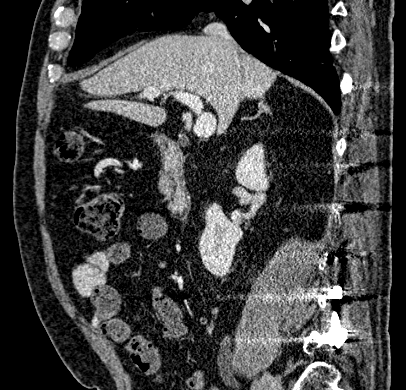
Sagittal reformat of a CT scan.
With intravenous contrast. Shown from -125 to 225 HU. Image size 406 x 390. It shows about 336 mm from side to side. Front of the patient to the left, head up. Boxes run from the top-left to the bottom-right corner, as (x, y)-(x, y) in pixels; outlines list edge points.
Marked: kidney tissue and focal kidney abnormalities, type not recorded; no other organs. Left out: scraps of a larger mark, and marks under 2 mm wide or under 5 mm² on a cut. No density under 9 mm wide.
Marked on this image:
Right kidney tissue: in two parts, outline (214, 206) (221, 206) (226, 217) (232, 223) (237, 224) (240, 228) (238, 241) (236, 243) (233, 254) (232, 263) (224, 276) (215, 276) (206, 267) (203, 261) (200, 248) (200, 241) (202, 239) (209, 215) (208, 210) and outline (254, 146) (259, 146) (263, 150) (264, 156) (266, 158) (266, 169) (269, 180) (269, 185) (260, 190) (249, 188) (240, 184) (236, 175) (241, 157) (247, 150).
The right kidney shows no marked lesion here.